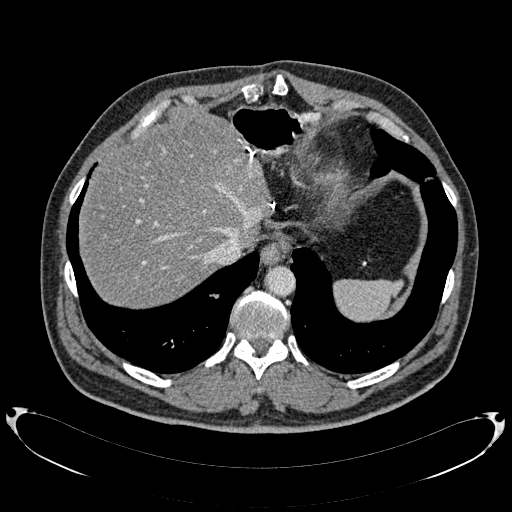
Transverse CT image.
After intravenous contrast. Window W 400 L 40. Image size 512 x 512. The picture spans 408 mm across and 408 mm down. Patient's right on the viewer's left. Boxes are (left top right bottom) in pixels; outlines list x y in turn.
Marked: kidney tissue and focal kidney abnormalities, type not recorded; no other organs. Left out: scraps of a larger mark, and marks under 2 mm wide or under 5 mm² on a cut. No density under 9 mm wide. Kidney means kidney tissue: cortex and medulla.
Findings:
No kidney is on this slice, which lies roughly 8 cm above the level of the kidneys.